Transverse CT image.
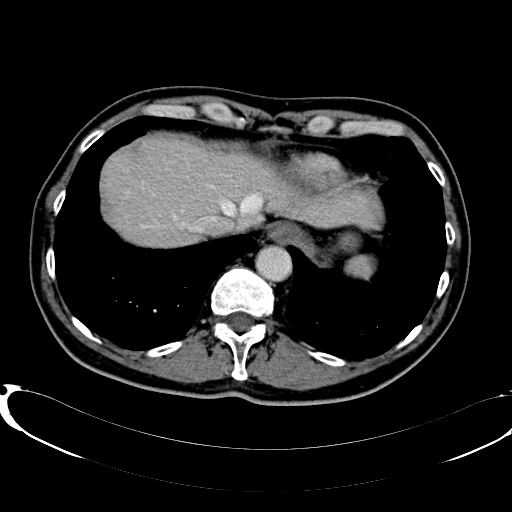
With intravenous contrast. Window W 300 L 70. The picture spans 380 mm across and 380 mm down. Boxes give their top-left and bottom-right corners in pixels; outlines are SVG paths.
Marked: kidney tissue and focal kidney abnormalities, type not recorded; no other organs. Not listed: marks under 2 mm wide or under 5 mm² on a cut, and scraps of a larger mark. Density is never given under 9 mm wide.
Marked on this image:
No kidney is on this slice, which lies roughly 8 cm above the level of the kidney.